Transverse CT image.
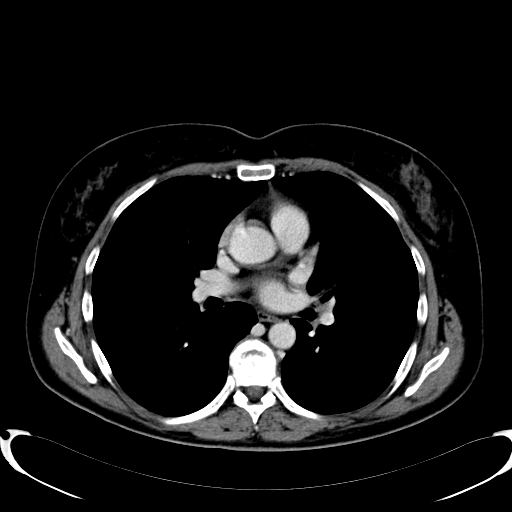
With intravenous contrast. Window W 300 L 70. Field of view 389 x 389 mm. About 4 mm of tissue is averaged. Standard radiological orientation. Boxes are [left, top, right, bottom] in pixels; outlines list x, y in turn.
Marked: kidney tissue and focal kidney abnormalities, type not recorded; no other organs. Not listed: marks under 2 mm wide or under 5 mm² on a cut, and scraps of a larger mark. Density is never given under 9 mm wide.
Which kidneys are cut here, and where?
The slice lies above the level of the kidneys, by roughly 12 cm; no kidney tissue is cut.
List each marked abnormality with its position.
None.